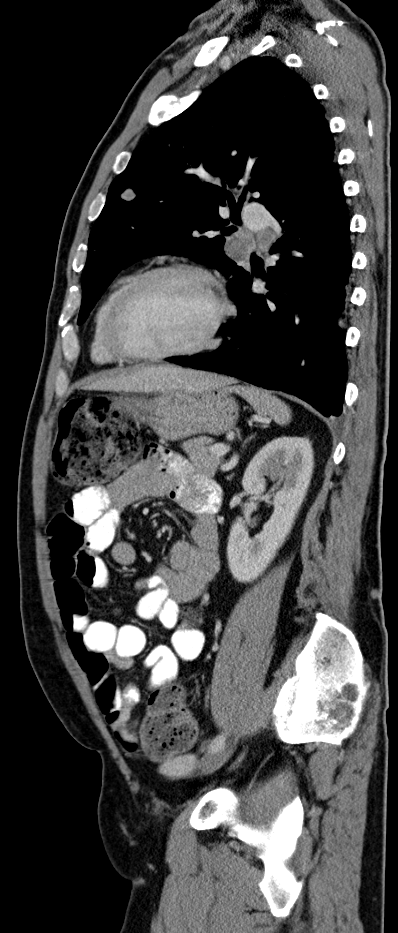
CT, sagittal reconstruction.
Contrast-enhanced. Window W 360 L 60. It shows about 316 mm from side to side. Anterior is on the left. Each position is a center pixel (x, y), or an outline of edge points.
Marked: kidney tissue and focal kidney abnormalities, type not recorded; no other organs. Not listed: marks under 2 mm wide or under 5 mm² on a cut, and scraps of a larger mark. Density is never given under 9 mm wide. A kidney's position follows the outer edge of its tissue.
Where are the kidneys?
Left kidney tissue: outline (282, 436) (303, 437) (309, 440) (311, 450) (313, 453) (311, 481) (299, 506) (299, 511) (292, 521) (293, 527) (288, 537) (279, 549) (276, 557) (258, 579) (250, 582) (240, 582) (235, 578) (227, 560) (227, 544) (230, 529) (234, 521) (237, 518) (241, 518) (248, 526) (247, 530) (249, 537) (253, 537) (258, 532) (261, 531) (262, 527) (270, 517) (275, 507) (272, 501) (276, 496) (273, 492) (276, 492) (284, 482) (282, 480) (276, 480) (266, 477) (265, 492) (258, 495) (251, 494) (243, 488) (243, 475) (247, 466) (254, 456) (273, 439).
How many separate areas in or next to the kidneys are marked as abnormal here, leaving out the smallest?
None to list on this cut.